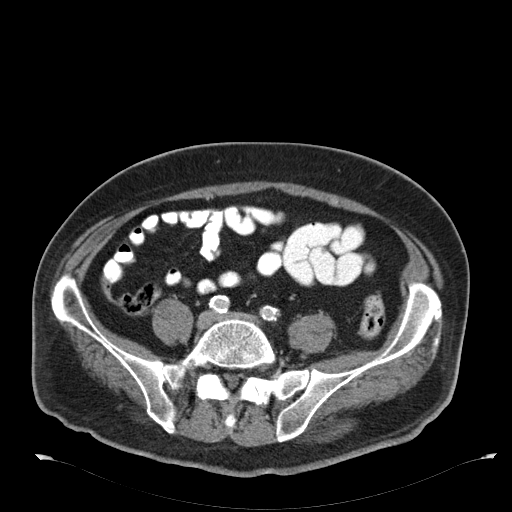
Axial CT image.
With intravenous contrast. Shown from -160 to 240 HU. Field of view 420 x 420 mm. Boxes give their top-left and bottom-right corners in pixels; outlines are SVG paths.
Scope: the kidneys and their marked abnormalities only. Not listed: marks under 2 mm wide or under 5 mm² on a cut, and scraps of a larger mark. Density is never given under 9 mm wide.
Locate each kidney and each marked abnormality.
This slice is roughly 8 cm below the level of the kidneys and shows no kidney.